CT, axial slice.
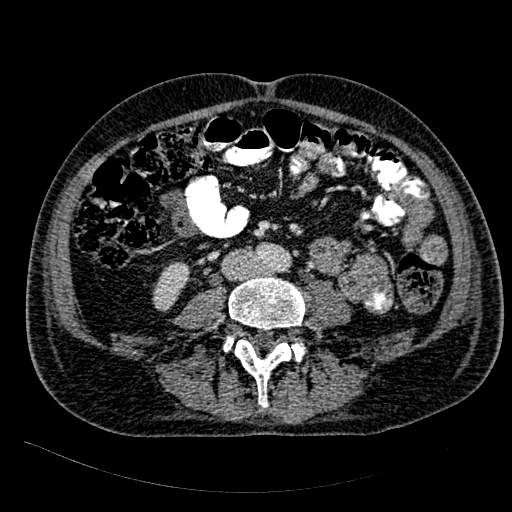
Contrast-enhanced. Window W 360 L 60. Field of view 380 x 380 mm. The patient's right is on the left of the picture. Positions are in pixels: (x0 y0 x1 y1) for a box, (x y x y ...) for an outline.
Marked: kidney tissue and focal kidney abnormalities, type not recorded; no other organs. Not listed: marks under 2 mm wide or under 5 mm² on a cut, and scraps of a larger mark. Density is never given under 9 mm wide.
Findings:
Right kidney tissue: outline (176 264 188 266 189 271 188 280 179 292 178 297 173 305 166 311 157 310 154 301 154 294 161 282 164 273 172 265); the slice crosses its lower pole. No left kidney on this image.
The right kidney shows no marked lesion here.